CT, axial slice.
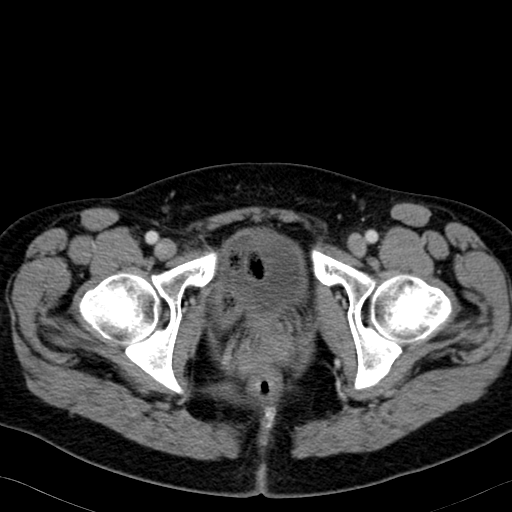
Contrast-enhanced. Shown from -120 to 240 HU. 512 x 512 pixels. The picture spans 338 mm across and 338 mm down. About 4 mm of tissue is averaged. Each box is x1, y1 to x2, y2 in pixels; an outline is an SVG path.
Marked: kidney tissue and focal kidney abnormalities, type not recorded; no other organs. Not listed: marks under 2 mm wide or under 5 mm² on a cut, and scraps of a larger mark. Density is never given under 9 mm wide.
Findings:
No kidney is on this slice, which lies roughly 17 cm below the level of the kidneys.